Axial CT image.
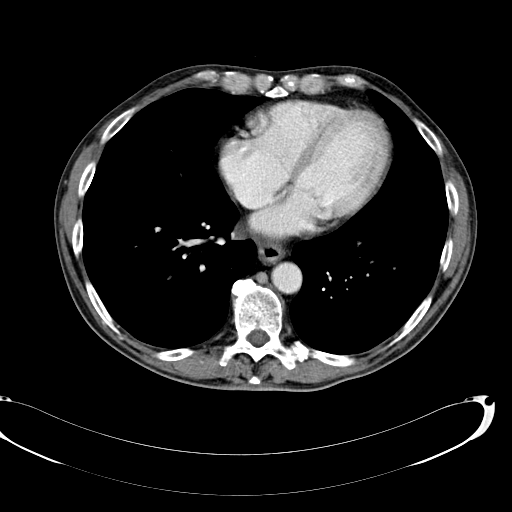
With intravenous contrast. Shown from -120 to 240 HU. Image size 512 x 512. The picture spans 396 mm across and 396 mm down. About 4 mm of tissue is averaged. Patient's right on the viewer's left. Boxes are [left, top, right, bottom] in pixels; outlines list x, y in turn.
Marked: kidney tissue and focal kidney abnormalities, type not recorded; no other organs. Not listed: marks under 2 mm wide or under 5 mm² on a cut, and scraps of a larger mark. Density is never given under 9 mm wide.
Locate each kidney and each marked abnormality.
No kidney is on this slice, which lies about 7 cm above the level of the kidney.